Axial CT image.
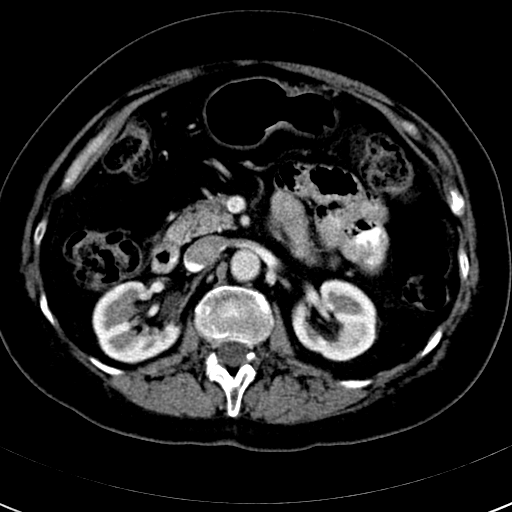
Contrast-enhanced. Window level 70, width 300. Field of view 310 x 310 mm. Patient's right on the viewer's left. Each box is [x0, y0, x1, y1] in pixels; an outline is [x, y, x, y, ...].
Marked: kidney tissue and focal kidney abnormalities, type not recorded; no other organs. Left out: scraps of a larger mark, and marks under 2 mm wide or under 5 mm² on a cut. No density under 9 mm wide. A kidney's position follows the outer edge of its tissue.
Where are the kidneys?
The right renal parenchyma is at [92, 279, 180, 364], cut through its mid portion. Left kidney tissue: [290, 279, 377, 363].
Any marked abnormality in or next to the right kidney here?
No. The right kidney shows no marked abnormality here.
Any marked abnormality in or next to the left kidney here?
No. The left kidney shows no marked abnormality here.